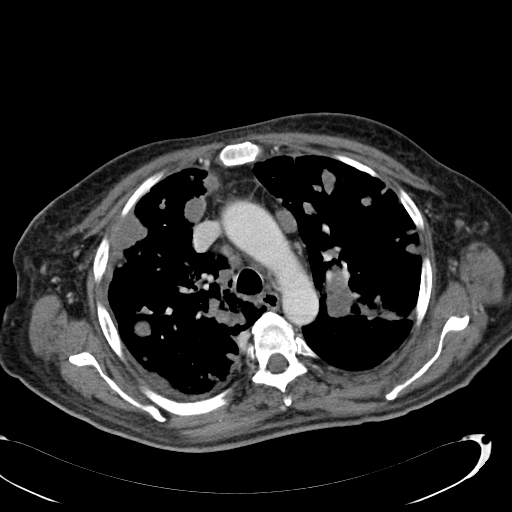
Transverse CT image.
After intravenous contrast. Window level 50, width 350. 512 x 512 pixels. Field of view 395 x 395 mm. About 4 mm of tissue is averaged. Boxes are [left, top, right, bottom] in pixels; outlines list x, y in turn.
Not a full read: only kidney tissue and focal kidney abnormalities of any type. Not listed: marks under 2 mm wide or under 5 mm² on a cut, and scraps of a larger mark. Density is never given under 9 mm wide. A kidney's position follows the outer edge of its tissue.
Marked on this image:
This slice is about 17 cm above the level of the kidneys and shows no kidney.